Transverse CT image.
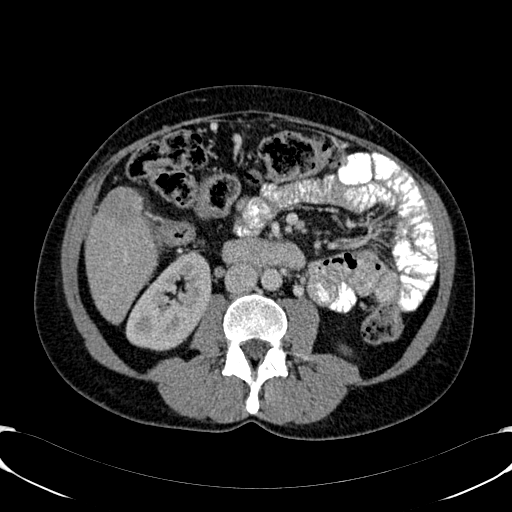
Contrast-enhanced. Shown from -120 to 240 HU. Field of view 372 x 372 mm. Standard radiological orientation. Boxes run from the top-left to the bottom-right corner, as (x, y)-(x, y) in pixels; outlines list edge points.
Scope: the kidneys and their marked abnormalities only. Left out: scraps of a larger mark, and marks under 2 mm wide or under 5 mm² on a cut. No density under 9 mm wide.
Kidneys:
Right kidney tissue: (124, 252)-(213, 352). Left kidney (334, 342)-(355, 357).
No focal abnormality is marked in either kidney on this image.